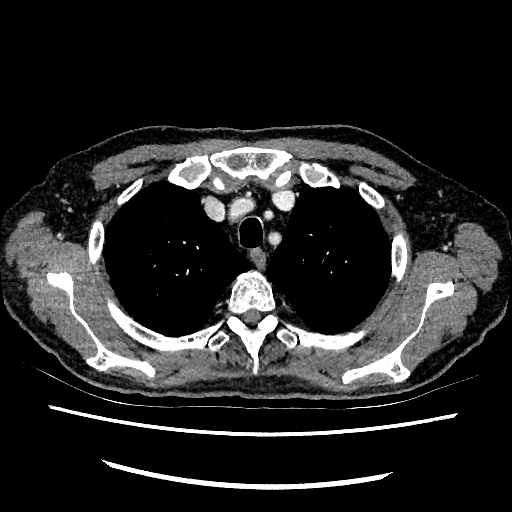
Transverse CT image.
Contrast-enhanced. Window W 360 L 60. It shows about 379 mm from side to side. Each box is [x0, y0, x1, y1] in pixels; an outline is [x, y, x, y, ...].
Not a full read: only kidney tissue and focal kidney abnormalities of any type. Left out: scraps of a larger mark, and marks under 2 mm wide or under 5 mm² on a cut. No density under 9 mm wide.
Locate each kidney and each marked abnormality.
No kidney is on this slice, which lies about 24 cm above the level of the kidneys.